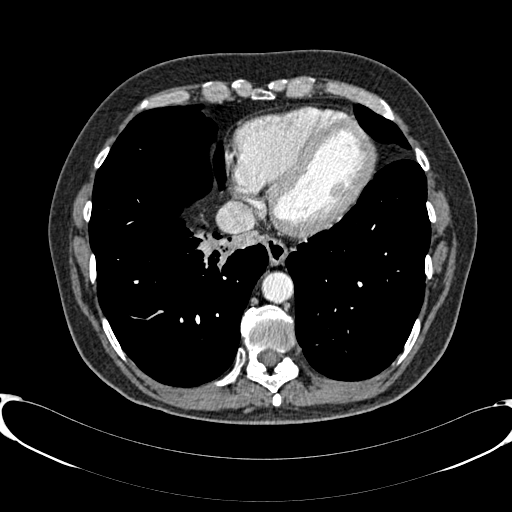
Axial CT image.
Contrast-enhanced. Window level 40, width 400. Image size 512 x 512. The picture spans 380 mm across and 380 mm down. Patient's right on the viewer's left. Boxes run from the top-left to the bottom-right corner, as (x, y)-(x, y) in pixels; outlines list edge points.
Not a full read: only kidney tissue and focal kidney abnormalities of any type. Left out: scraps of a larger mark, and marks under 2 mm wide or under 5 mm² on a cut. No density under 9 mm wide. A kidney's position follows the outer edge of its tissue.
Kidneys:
The slice lies above the level of the kidneys, by about 9 cm; no kidney tissue is cut.